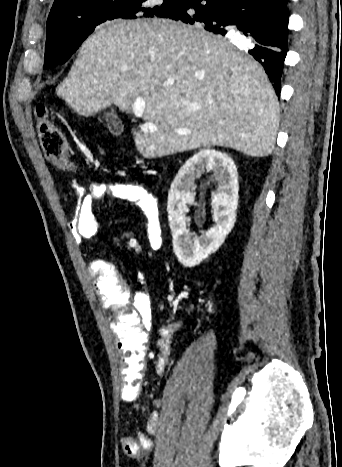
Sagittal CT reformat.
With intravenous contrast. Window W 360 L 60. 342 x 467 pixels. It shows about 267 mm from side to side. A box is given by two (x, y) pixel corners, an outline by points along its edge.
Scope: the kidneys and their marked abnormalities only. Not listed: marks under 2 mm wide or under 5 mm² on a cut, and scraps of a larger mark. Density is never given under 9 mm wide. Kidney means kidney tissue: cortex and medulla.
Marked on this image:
Right kidney tissue: (165, 147)-(242, 268).
No focal lesion is recorded in the right kidney on this cut.